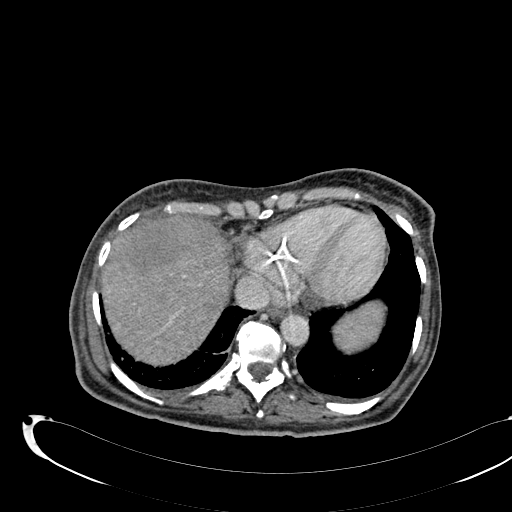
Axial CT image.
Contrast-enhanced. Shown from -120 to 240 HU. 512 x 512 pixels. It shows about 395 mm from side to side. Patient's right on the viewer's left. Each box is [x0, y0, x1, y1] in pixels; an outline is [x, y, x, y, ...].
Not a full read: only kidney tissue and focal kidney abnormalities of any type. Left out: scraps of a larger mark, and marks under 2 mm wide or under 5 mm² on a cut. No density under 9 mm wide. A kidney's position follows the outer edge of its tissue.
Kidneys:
This slice is roughly 4 cm above the level of the kidneys and shows no kidney.